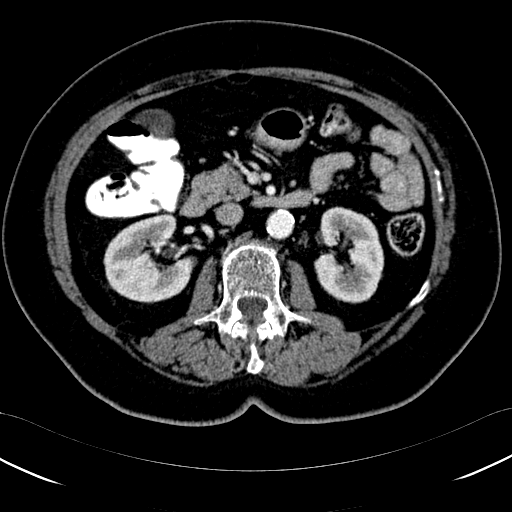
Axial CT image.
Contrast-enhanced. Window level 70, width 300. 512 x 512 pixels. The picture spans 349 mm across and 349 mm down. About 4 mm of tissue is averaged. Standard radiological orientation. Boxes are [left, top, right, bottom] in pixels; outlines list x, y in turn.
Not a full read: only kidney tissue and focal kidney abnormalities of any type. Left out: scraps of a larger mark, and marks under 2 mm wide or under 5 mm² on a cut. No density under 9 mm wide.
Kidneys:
Right kidney [102, 214, 199, 304], at the level of its mid portion. The left renal parenchyma is at [312, 204, 386, 304].
The right kidney shows no marked focal abnormality here.